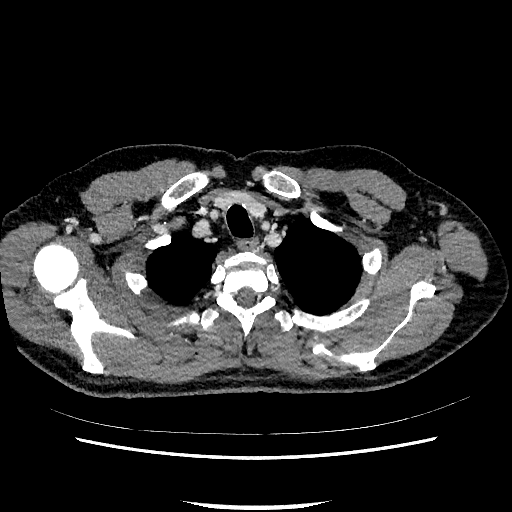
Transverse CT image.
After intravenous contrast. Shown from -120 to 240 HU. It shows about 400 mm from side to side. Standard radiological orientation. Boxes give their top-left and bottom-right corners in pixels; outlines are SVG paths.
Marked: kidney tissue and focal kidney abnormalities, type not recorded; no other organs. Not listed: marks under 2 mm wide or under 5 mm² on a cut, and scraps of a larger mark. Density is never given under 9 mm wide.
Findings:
This slice is about 25 cm above the level of the kidneys and shows no kidney.